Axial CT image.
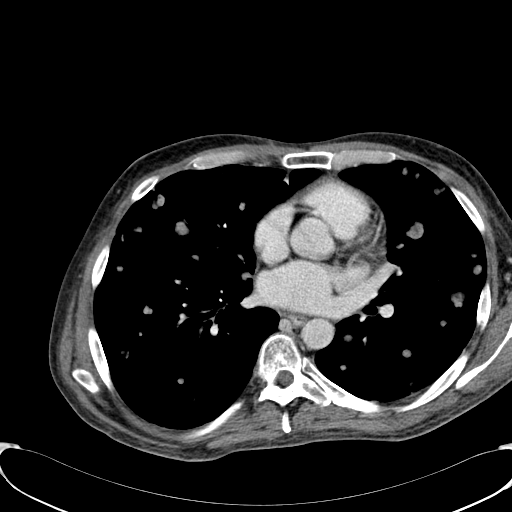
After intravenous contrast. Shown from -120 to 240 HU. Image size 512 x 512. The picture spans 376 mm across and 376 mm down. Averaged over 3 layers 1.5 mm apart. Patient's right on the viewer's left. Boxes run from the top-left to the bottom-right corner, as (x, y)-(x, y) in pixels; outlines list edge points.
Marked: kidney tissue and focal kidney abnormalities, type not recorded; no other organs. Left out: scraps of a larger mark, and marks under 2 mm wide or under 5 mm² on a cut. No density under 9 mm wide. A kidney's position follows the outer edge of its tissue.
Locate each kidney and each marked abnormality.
This slice is about 13 cm above the level of the kidneys and shows no kidney.